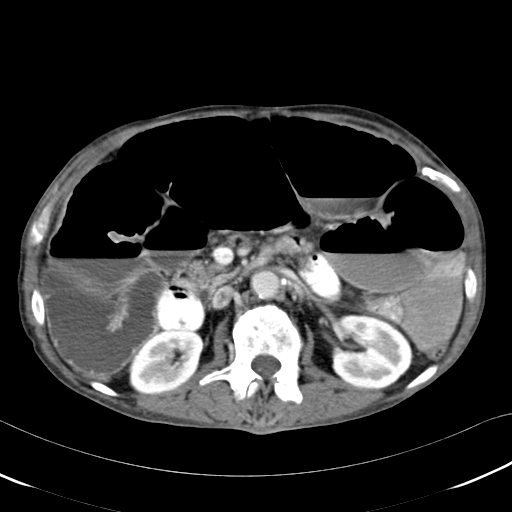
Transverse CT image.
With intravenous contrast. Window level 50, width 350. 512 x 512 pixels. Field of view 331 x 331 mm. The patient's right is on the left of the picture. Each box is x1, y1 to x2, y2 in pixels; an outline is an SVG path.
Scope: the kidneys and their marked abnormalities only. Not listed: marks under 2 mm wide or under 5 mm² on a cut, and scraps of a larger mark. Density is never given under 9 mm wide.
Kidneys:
The right renal parenchyma is at x1=130 y1=330 x2=205 y2=395. Left kidney x1=331 y1=314 x2=413 y2=390.
No focal abnormality is recorded in either kidney on this cut.